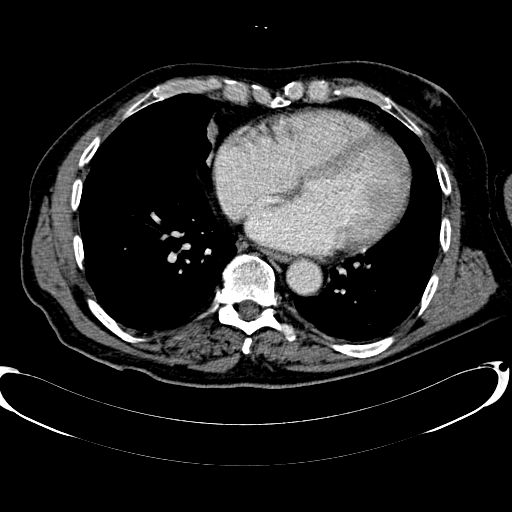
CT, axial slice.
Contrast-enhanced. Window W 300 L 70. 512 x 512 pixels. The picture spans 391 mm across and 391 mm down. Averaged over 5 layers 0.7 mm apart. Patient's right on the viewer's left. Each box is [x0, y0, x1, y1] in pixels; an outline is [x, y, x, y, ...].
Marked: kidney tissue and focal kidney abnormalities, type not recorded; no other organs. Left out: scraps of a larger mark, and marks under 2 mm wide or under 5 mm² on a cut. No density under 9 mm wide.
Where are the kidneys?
The slice lies above the level of the kidneys, by roughly 10 cm; no kidney tissue is cut.
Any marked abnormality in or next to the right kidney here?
No.
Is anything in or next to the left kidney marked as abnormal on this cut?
No.